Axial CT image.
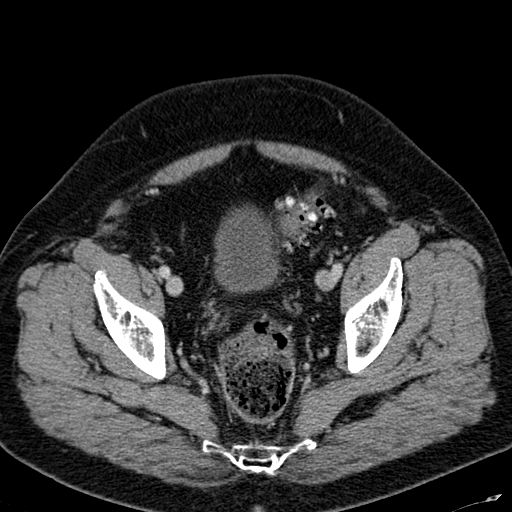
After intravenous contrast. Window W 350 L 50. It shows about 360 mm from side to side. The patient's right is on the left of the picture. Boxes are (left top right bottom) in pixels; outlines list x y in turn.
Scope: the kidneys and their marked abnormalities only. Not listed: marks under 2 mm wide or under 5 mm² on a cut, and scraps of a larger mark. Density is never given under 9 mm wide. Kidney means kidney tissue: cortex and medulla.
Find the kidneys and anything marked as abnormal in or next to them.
The slice lies below the level of the kidneys, by roughly 14 cm; no kidney tissue is cut.